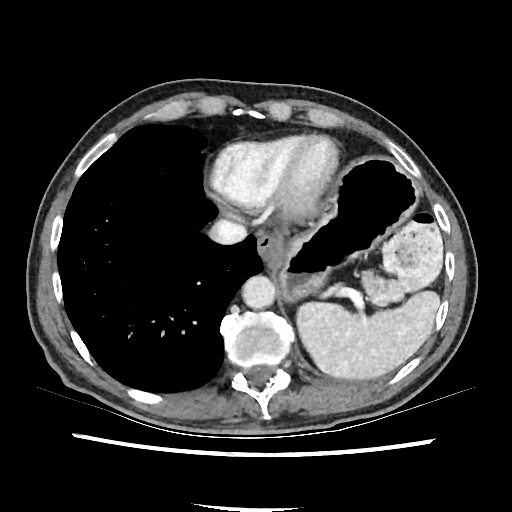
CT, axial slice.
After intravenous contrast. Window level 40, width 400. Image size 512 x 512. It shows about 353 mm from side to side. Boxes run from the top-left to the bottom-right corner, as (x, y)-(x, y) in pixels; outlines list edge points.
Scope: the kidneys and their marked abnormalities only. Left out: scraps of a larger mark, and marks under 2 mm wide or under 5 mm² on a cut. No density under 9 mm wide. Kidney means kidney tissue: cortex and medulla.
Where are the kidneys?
No kidney is on this slice, which lies less than 3 cm above the level of the kidneys.
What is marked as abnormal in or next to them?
None.